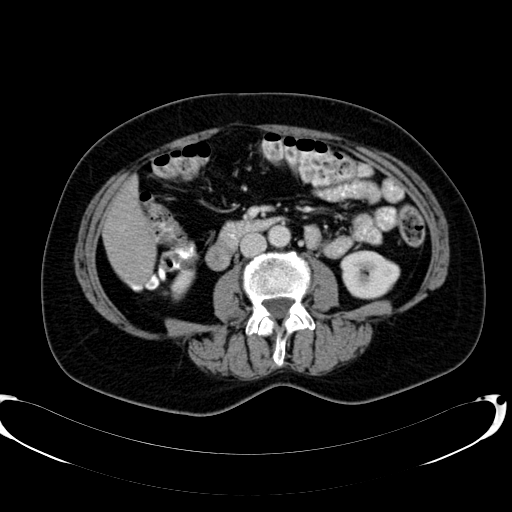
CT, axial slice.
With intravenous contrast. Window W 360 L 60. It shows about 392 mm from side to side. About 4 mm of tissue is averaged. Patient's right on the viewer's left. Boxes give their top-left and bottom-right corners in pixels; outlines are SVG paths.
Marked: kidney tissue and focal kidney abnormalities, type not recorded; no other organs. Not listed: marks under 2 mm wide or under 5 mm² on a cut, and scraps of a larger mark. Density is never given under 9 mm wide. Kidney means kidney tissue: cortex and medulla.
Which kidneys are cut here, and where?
The right renal parenchyma is at x1=170 y1=268 x2=197 y2=300, at the level of its lower pole. Left kidney tissue: x1=339 y1=249 x2=402 y2=301, cut through its lower pole.
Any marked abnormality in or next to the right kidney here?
No. No focal abnormality is marked in the right kidney on this image.
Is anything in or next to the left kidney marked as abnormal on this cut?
No. The left kidney shows no marked abnormality here.